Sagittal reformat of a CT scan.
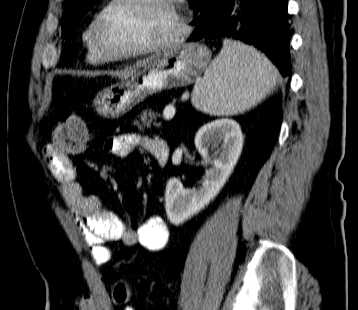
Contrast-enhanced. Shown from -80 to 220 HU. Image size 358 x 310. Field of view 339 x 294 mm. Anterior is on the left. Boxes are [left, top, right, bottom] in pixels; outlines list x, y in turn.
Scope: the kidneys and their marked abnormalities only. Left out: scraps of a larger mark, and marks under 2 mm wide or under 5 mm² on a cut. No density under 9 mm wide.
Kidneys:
Left kidney tissue: [163, 115, 245, 226].
The left kidney shows no marked abnormality here.